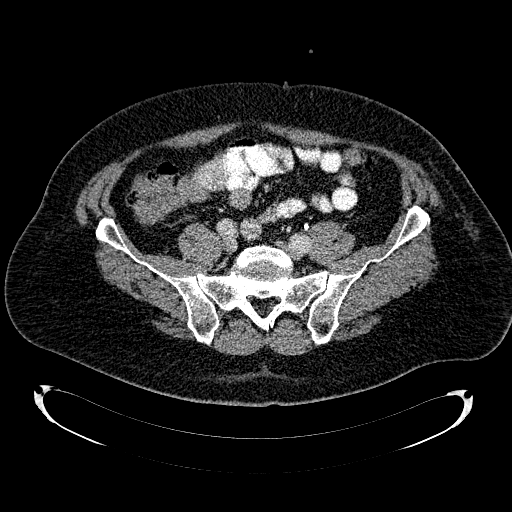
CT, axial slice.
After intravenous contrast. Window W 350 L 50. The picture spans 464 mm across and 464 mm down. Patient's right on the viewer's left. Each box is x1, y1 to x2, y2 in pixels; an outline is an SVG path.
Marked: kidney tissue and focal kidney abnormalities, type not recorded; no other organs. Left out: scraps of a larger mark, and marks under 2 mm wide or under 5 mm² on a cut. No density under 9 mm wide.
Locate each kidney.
The slice lies below the level of the kidneys, by roughly 8 cm; no kidney tissue is cut.
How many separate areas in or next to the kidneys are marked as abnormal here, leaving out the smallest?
None.